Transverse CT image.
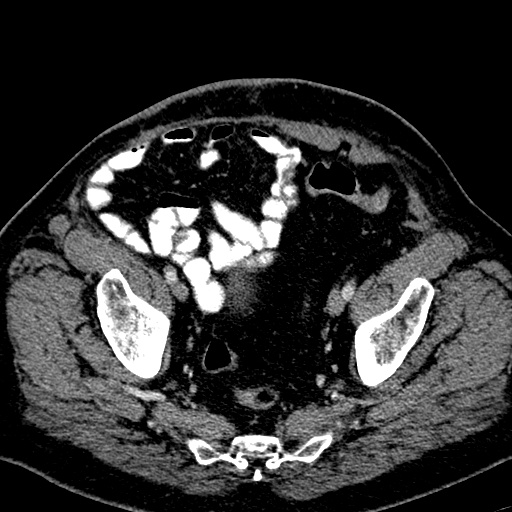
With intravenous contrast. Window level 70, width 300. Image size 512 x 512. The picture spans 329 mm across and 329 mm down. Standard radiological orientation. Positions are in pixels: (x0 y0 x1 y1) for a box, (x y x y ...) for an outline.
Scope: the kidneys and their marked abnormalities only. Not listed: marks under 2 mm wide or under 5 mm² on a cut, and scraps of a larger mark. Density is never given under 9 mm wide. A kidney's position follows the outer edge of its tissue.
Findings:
No kidney is on this slice, which lies about 11 cm below the level of the kidneys.